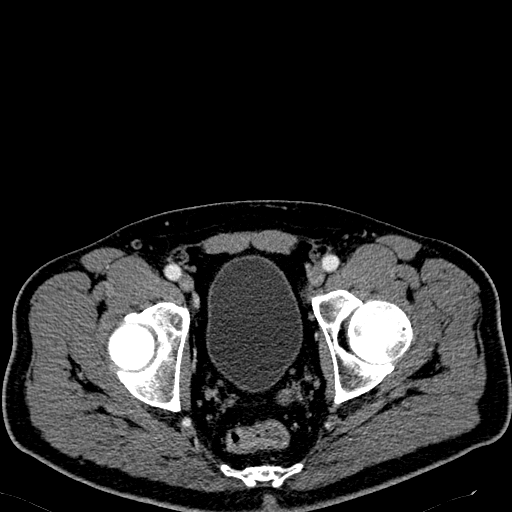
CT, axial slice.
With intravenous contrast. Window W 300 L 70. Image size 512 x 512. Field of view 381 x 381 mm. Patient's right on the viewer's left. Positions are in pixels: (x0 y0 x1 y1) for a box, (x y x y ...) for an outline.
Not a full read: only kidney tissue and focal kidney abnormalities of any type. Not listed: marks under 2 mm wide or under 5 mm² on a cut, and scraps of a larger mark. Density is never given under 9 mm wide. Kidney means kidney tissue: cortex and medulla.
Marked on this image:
This slice is roughly 18 cm below the level of the kidneys and shows no kidney.